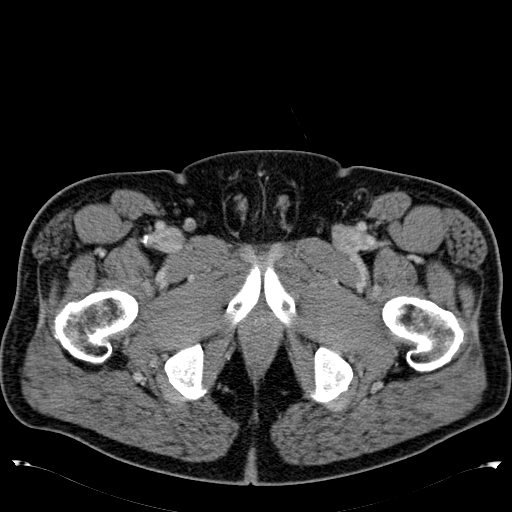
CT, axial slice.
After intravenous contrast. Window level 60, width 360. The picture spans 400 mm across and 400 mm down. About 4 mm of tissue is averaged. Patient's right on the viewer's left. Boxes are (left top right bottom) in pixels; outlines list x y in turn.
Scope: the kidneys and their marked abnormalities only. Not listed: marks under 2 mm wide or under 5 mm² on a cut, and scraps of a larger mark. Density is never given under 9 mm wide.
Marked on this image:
This slice is about 21 cm below the level of the kidneys and shows no kidney.